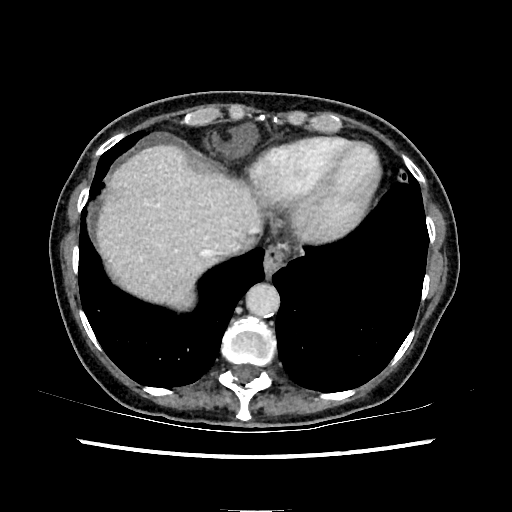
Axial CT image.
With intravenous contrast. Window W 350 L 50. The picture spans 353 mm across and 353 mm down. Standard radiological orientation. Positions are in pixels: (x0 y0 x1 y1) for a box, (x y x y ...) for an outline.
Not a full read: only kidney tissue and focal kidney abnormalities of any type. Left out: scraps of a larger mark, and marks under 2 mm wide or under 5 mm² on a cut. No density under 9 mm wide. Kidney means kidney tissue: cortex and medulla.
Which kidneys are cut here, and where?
This slice is about 5 cm above the level of the kidneys and shows no kidney.
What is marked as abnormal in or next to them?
None.